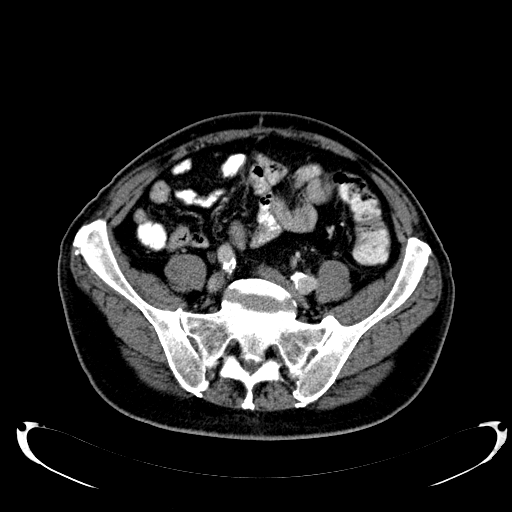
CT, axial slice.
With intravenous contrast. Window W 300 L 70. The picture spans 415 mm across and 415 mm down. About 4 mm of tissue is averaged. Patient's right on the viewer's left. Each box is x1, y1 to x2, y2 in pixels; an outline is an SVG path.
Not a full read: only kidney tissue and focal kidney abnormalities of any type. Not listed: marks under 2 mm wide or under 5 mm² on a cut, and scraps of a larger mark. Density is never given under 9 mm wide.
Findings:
No kidney is on this slice, which lies roughly 6 cm below the level of the kidneys.